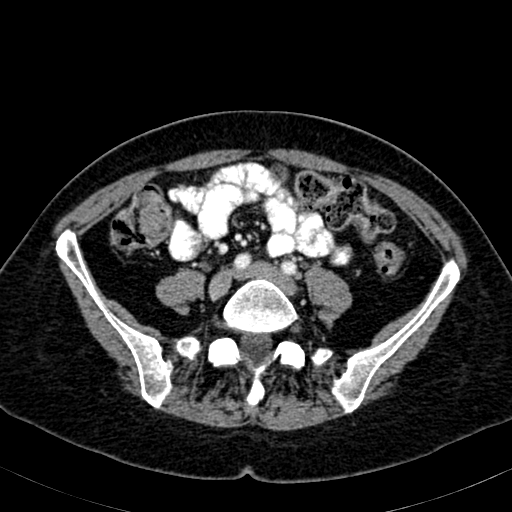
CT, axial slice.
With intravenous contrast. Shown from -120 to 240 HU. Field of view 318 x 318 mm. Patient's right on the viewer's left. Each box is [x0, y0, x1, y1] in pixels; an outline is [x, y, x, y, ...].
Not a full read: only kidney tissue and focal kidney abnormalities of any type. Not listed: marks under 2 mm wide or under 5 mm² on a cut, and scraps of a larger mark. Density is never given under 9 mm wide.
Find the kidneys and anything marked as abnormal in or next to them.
No kidney is on this slice, which lies roughly 7 cm below the level of the kidneys.